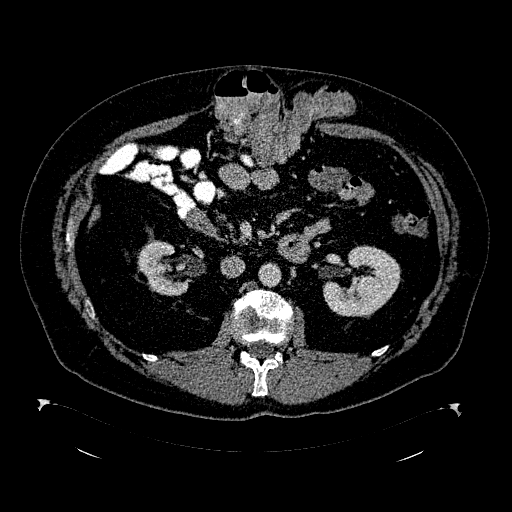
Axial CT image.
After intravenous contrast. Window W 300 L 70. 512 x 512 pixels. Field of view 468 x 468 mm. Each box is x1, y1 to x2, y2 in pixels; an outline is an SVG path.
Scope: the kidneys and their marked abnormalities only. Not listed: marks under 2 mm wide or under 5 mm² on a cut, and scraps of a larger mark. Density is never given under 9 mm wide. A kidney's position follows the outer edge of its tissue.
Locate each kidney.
Right kidney tissue: outline M151 243H169L174 247L172 254L165 256L162 259V260L168 267L166 271V274L175 281L187 282V291L176 296H164L154 292L150 288L145 276L139 268V256L146 246Z; the slice crosses its middle third. Left kidney tissue: outline M358 246H373L387 252L394 257L400 267V284L392 298L379 310L371 315L365 317L344 316L334 311L326 302L323 295V285L326 282H335L348 291L353 292L356 289L358 280L361 277L371 273V271L368 268L353 267L348 262V253L353 248Z, at the level of its middle third.
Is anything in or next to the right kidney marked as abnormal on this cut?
No. No focal abnormality is recorded in the right kidney on this cut.
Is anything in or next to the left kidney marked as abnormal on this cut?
No. No focal abnormality is marked in the left kidney on this image.